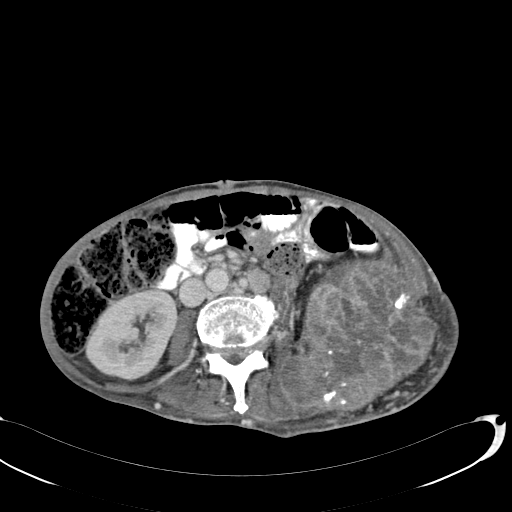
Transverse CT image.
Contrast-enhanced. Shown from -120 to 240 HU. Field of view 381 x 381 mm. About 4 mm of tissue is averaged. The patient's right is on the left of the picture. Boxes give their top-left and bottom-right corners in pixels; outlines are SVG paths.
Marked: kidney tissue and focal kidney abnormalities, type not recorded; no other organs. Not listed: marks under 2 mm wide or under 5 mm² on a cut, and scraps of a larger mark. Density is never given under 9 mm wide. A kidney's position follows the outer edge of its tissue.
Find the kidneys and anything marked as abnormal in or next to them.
Right kidney x1=84 y1=288 x2=179 y2=382. There is no left kidney.
No focal abnormality is recorded in the right kidney on this cut.